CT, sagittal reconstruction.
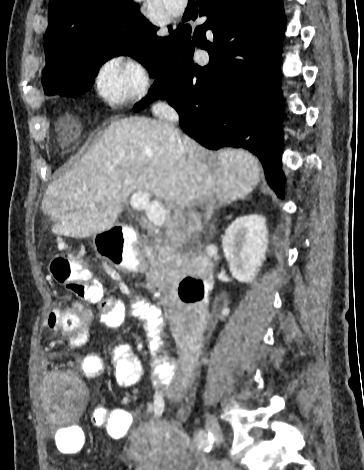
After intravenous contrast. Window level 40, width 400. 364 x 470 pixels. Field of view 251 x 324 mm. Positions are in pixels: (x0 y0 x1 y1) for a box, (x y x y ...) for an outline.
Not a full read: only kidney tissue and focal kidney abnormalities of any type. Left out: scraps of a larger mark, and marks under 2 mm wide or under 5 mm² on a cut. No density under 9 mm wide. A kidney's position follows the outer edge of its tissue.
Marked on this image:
Right kidney (220 214 270 283).
No focal abnormality is marked in the right kidney on this image.